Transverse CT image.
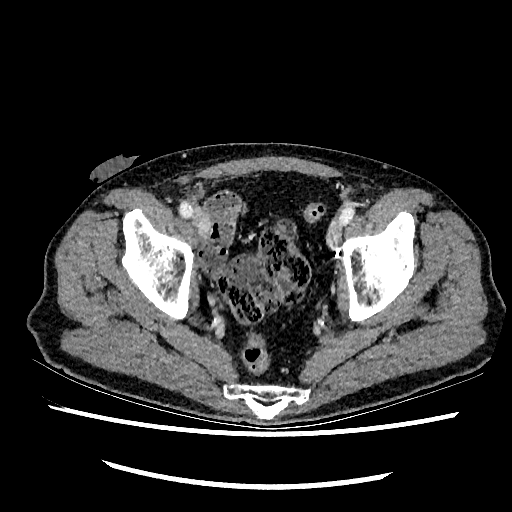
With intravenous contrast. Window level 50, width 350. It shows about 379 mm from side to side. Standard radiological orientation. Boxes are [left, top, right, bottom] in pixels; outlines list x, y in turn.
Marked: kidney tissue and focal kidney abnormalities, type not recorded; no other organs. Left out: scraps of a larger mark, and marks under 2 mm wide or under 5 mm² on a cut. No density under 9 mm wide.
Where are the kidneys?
No kidney is on this slice, which lies about 15 cm below the level of the kidneys.
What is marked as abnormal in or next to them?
None.